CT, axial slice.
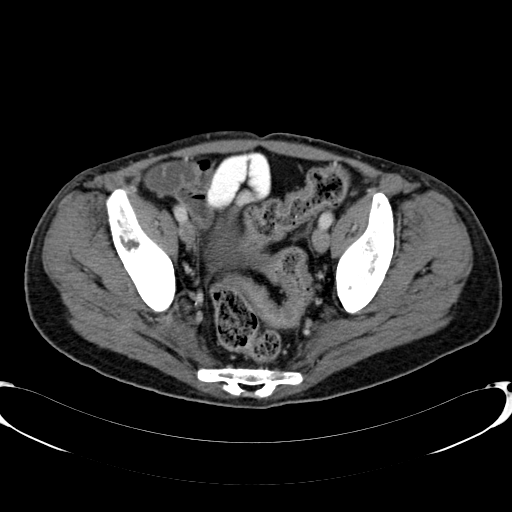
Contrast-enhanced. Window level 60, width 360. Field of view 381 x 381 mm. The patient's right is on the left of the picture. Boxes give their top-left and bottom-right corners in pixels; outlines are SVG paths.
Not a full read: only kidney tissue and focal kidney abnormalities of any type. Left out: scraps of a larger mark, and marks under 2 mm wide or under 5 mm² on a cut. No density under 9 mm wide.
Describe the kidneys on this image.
No kidney is on this slice, which lies roughly 14 cm below the level of the kidneys.